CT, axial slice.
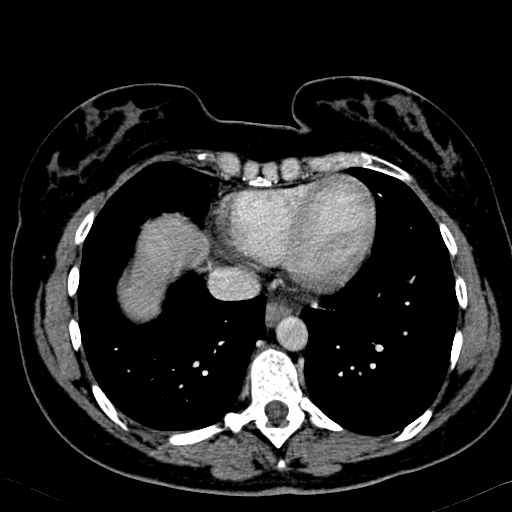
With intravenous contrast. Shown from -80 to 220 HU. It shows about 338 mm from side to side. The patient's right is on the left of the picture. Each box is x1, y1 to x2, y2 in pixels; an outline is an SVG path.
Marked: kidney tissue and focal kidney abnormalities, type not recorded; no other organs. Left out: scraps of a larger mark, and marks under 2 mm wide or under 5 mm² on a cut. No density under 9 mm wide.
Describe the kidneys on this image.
This slice is about 5 cm above the level of the kidneys and shows no kidney.